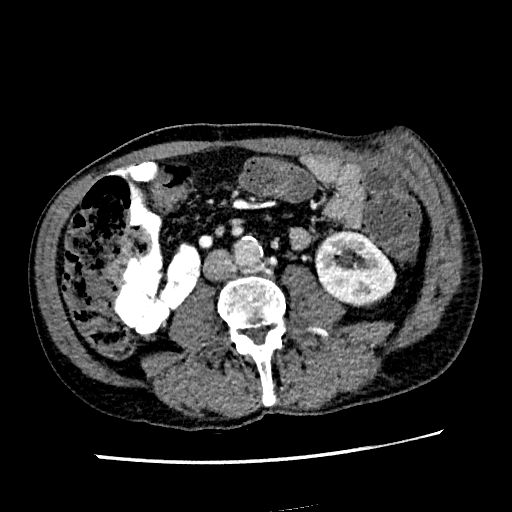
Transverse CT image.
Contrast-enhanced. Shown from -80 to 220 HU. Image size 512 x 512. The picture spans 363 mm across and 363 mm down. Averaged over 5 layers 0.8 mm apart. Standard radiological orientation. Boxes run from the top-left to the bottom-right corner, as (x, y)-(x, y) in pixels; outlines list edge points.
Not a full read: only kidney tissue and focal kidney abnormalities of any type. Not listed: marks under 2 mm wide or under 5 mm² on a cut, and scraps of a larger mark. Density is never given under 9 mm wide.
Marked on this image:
The right kidney is not seen on this cut. Left kidney (314, 229)-(398, 307).
The left kidney shows no marked focal lesion here.